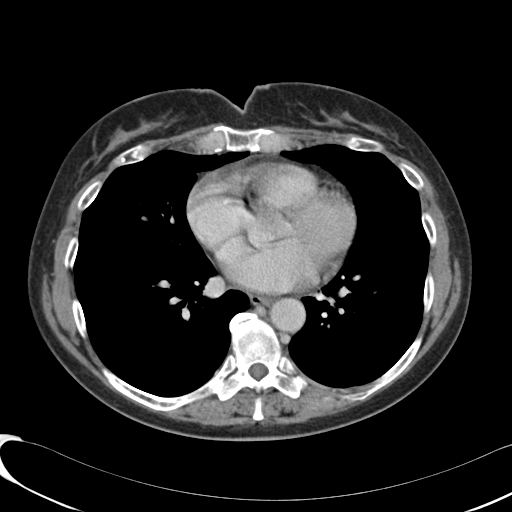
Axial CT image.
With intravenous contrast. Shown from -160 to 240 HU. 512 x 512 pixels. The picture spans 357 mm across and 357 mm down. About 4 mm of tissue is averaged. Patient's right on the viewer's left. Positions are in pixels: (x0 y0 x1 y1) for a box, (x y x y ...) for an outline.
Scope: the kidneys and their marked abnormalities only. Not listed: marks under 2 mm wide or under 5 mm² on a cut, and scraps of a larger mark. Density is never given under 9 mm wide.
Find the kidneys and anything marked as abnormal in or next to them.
No kidney is on this slice, which lies roughly 10 cm above the level of the kidneys.